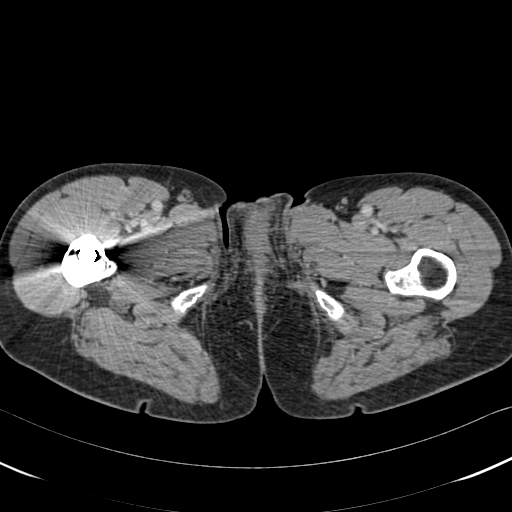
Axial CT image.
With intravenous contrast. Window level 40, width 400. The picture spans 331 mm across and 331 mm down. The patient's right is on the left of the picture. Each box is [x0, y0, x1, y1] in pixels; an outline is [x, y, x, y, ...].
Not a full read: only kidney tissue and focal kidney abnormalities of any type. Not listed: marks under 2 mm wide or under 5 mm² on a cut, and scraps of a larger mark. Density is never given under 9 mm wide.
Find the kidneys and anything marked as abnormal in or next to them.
This slice is roughly 17 cm below the level of the kidneys and shows no kidney.